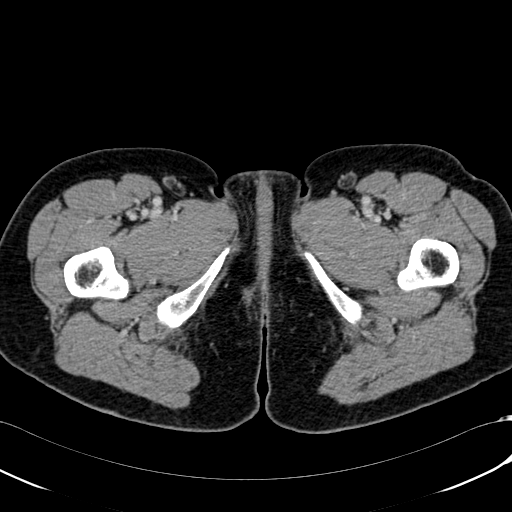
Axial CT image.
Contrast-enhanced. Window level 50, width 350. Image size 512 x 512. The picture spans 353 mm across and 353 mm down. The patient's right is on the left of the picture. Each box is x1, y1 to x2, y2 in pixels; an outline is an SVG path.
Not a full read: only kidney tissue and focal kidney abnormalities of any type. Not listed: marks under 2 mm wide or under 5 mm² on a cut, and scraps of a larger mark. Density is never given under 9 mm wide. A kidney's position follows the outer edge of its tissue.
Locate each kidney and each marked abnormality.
No kidney is on this slice, which lies about 23 cm below the level of the kidneys.